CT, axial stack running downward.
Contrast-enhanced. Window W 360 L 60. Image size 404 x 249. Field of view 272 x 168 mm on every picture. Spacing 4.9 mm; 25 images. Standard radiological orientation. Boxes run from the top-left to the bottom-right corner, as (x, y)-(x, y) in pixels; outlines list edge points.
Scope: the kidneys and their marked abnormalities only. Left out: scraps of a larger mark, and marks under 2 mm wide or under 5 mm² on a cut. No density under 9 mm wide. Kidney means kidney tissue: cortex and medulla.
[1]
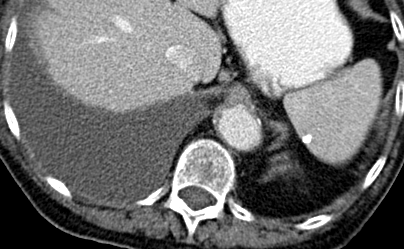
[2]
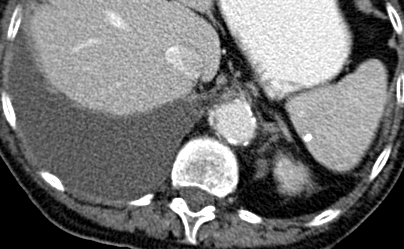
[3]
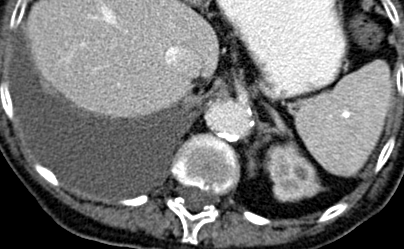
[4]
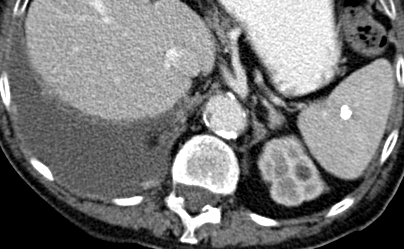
Left kidney: first seen on image 2. Image 2: left kidney (274, 156)-(311, 194). A focal lesion on the left continues beyond image 4.
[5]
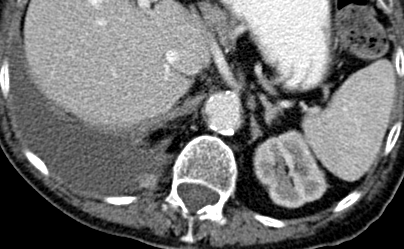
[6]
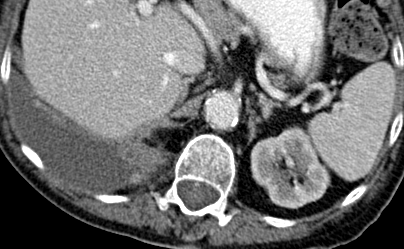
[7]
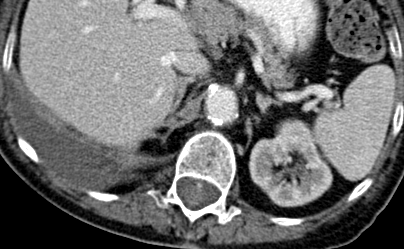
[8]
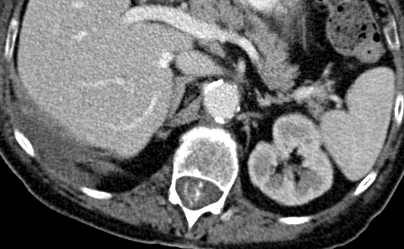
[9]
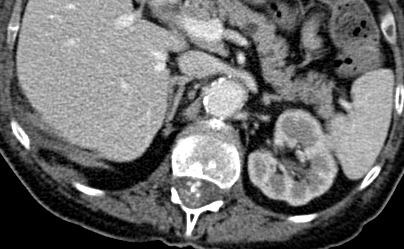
Image 5: left kidney (252, 129)-(329, 210). 14 x 11 mm focal lesion of the left kidney, lateral upper third, on images 3 to 5, widest on image 4 at (293, 161)-(313, 183); mean about 10 HU, darker than the nearby kidney tissue (about 115 HU).
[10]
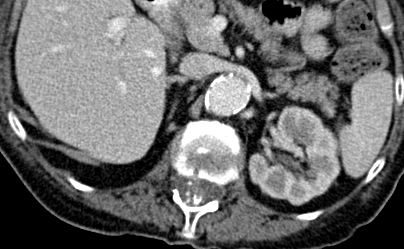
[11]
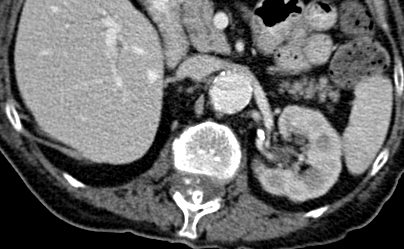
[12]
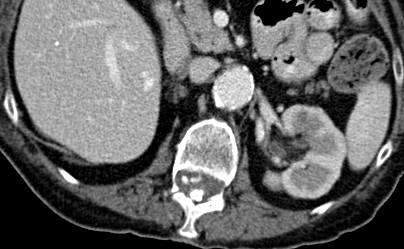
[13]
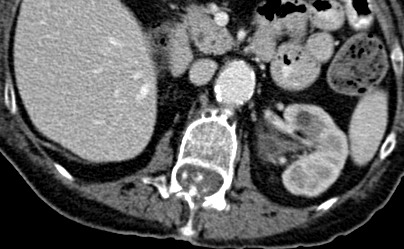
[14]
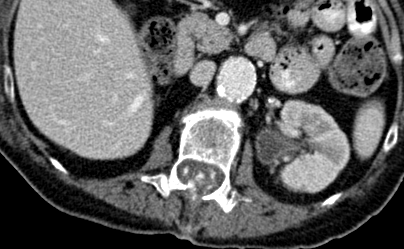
On image 11, left kidney (252, 104)-(343, 203). The left kidney has a focal lesion of 12 x 10 mm, anterior middle third, on images 12 to 14, widest on image 13 at (295, 110)-(313, 127); about 5 HU inside, close to water in density.
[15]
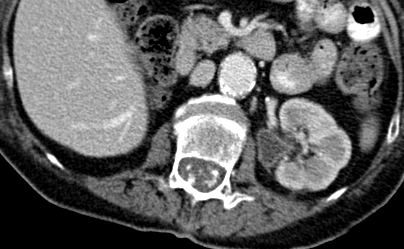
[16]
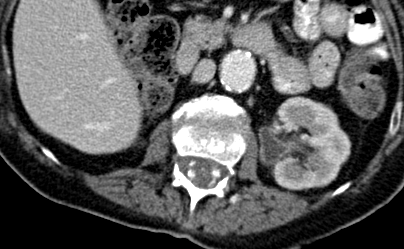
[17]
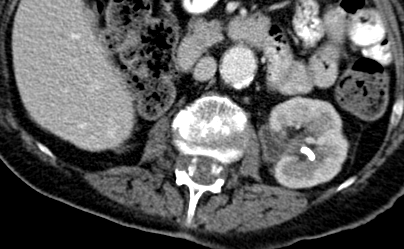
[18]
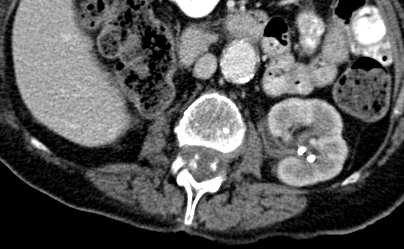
Image 18: left kidney (266, 96)-(350, 189).
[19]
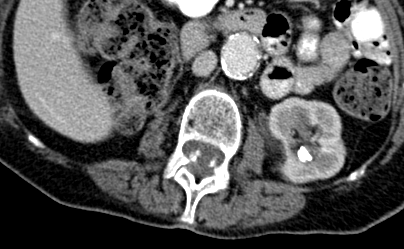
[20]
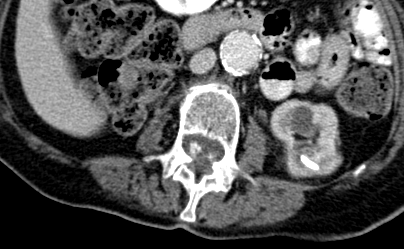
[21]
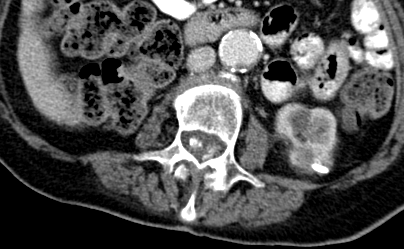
On image 20, left kidney (268, 98)-(342, 180). The left kidney has a focal lesion of 18 x 16 mm, anterior lower third, seen from image 19 to 21; on image 21 it is at (288, 106)-(312, 134); average density 25 HU, lower than the kidney tissue beside it (about 105 HU).
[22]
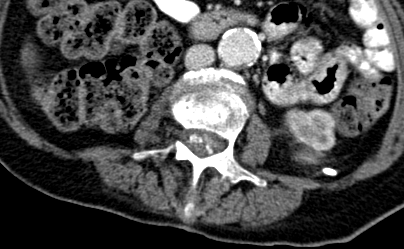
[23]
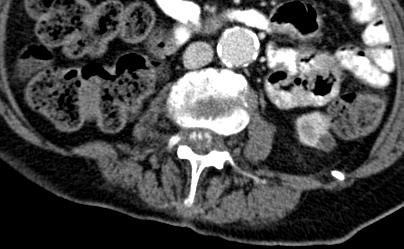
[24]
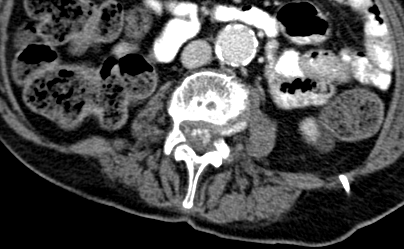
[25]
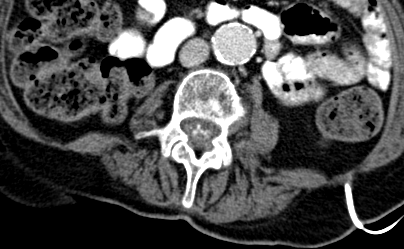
On image 22, left kidney (284, 108)-(337, 164). 15 x 13 mm focal lesion of the left kidney, lower third, on images 22 to 25, widest on image 24 at (313, 132)-(336, 154); average density 5 HU, close to water in density. Left kidney: last seen on image 24.
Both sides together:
The right kidney is absent.
Left kidney: about 12 cm long, about 180 mL of kidney tissue, four marked focal lesions seen on these images.